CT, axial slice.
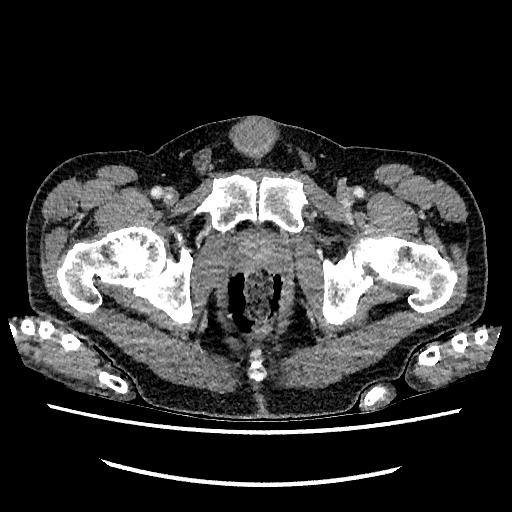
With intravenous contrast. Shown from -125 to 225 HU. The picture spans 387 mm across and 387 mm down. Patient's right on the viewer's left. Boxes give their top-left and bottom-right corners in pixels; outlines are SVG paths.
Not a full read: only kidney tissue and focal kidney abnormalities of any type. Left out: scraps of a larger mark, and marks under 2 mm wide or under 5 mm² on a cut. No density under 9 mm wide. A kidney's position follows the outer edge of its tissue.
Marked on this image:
This slice is roughly 20 cm below the level of the kidney and shows no kidney.